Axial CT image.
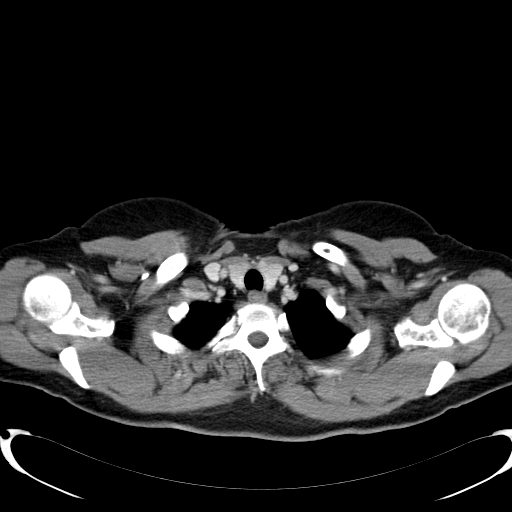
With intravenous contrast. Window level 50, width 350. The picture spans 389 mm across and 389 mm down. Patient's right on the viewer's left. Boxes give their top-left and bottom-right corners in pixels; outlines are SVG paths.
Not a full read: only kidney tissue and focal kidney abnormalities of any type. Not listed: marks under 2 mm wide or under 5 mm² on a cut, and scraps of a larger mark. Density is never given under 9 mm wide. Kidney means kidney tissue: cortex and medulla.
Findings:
This slice is about 24 cm above the level of the kidneys and shows no kidney.